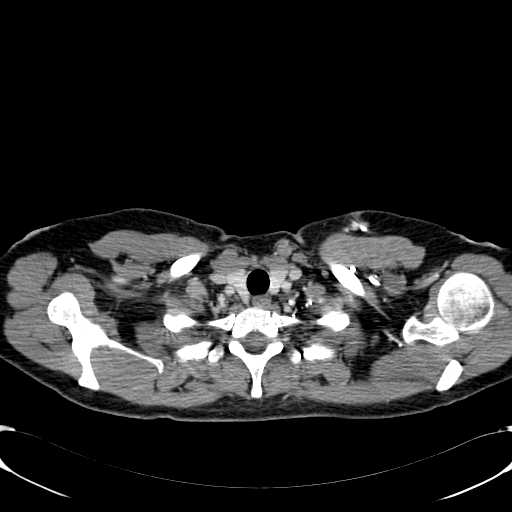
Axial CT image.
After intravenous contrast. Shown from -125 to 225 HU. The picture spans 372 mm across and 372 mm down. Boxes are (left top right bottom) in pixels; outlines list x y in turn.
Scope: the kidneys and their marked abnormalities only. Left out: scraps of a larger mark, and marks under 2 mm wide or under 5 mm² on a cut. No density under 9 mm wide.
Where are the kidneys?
No kidney is on this slice, which lies roughly 22 cm above the level of the kidneys.
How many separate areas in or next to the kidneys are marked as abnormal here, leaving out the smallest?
None.